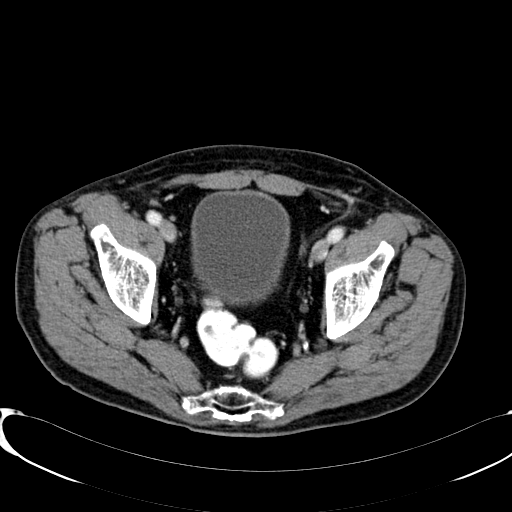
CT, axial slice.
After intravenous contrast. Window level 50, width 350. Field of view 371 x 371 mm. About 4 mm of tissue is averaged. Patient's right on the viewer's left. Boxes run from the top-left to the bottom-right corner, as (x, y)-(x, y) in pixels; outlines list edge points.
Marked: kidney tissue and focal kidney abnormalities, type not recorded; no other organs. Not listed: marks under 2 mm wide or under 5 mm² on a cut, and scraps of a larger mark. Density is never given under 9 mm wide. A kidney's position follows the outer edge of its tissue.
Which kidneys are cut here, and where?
This slice is about 15 cm below the level of the kidneys and shows no kidney.
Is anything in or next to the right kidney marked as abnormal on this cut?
No.
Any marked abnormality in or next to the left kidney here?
No.